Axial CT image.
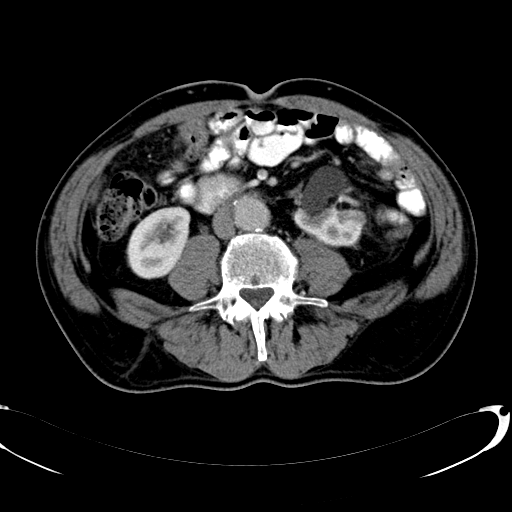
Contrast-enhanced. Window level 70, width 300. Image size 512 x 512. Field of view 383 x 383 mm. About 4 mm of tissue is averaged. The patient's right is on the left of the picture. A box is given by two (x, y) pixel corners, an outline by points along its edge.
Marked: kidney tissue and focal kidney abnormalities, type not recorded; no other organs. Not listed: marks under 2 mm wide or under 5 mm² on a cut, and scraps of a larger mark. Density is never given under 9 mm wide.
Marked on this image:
Right kidney tissue: outline (168, 207) (182, 207) (190, 215) (190, 223) (188, 224) (188, 237) (186, 245) (184, 246) (183, 253) (180, 256) (178, 263) (168, 272) (168, 274) (164, 275) (163, 277) (150, 279) (140, 277) (139, 275) (134, 273) (134, 271) (131, 269) (130, 264) (128, 263) (127, 249) (131, 235) (134, 232) (136, 226) (143, 221) (148, 215) (154, 213) (155, 211) (165, 209); the slice crosses its lower pole. Left kidney tissue: outline (299, 207) (302, 207) (307, 212) (322, 212) (331, 207) (335, 207) (340, 211) (360, 210) (363, 216) (365, 214) (366, 222) (364, 228) (361, 229) (361, 233) (358, 240) (353, 244) (330, 245) (314, 237) (301, 228) (294, 221) (293, 215), at the level of its interpolar region.
No focal abnormality is recorded in either kidney on this cut.